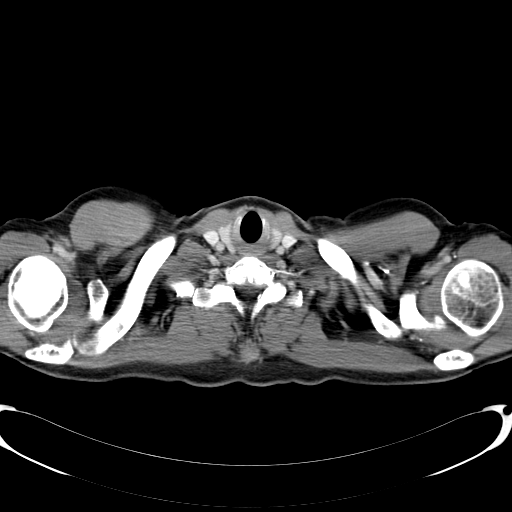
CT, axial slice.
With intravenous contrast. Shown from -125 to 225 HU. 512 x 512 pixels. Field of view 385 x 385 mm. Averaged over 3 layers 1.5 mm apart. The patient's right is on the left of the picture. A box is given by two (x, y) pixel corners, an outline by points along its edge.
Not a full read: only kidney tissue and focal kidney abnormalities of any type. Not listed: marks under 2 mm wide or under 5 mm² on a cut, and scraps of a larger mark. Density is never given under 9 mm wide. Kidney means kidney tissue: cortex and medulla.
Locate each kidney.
No kidney is on this slice, which lies about 32 cm above the level of the kidneys.
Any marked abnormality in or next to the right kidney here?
No.
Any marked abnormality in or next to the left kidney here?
No.